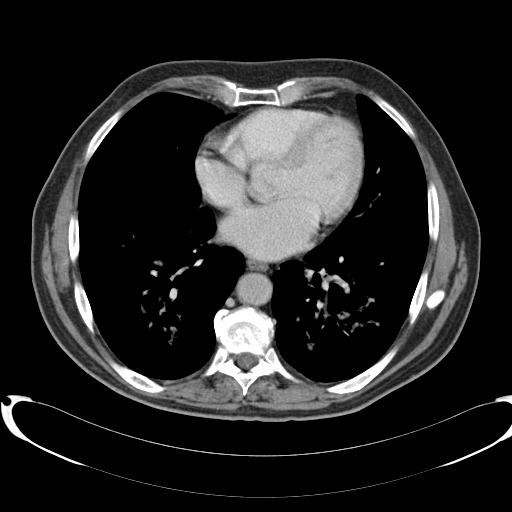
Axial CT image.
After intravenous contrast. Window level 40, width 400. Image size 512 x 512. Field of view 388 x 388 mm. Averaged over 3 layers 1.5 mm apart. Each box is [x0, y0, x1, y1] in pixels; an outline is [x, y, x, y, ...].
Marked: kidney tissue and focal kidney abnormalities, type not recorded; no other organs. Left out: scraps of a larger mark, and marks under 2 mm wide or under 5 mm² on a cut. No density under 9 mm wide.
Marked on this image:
The slice lies above the level of the kidneys, by about 13 cm; no kidney tissue is cut.